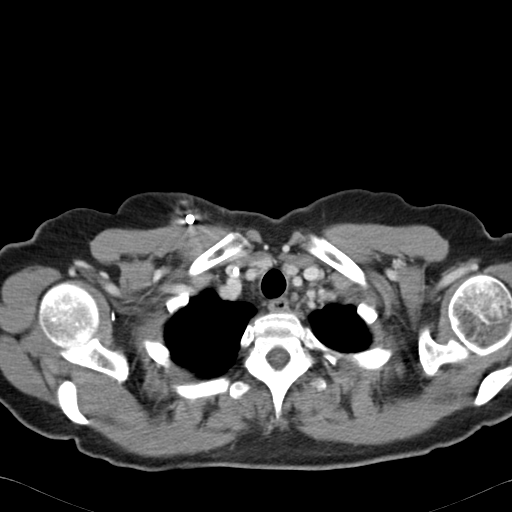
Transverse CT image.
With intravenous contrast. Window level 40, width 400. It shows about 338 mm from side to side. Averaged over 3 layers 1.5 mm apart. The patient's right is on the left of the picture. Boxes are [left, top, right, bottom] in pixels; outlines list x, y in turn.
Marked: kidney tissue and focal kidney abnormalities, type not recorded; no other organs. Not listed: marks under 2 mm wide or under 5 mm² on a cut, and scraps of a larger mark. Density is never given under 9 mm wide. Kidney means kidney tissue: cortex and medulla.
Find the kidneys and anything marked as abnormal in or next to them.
This slice is about 21 cm above the level of the kidneys and shows no kidney.